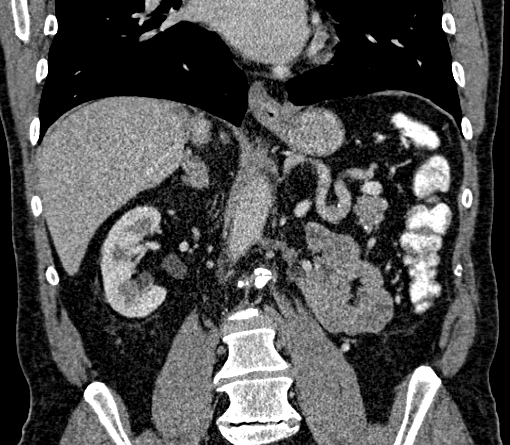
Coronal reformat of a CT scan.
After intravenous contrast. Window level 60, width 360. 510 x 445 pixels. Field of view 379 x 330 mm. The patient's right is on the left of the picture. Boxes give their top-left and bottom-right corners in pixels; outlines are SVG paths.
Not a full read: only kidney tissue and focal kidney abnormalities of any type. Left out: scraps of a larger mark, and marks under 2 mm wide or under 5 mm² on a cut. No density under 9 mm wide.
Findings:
Right kidney tissue: outline M137 207H153L158 211L160 215V222L157 231L149 233L139 244L141 246V251L131 260L134 263V268L130 278L136 285L140 287L148 285L162 286L166 290V296L162 304L152 314L147 317L130 318L118 313L108 303L106 293L104 291V281L101 270V262L103 256V244L107 238L108 233L115 223L124 214Z. The left kidney is absent.
No focal abnormality is recorded in the right kidney on this cut.